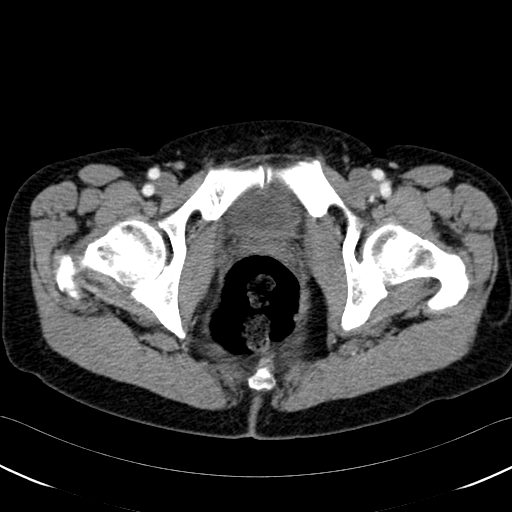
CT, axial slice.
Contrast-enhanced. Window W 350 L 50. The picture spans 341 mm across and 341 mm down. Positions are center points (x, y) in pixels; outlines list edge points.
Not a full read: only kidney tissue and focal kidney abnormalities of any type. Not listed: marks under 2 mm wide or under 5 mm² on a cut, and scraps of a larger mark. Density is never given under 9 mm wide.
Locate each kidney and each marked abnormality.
This slice is roughly 19 cm below the level of the kidneys and shows no kidney.